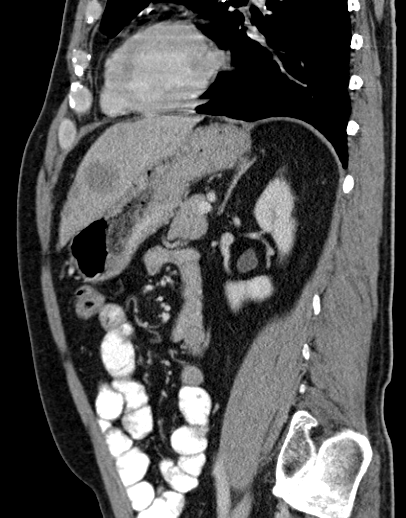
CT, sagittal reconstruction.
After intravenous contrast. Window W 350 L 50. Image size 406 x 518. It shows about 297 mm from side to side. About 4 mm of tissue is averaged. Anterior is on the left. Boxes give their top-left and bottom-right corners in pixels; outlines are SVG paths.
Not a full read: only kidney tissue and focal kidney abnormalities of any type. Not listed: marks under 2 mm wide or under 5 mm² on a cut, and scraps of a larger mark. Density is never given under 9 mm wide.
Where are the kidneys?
Left kidney tissue: in two parts, outline M260 276H266L270 279L272 289L271 293L262 300H252L248 298L243 301L237 309H234L230 305V302L227 297L226 286L230 282H247Z and outline M277 178H282L287 183L293 196L292 216L295 223V229L292 247L286 254H282L279 251L271 234L263 230L259 226L256 221L254 213L256 203L264 190L274 179Z.
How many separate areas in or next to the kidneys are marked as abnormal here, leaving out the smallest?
None.
No focal abnormality is marked in the left kidney on this image.